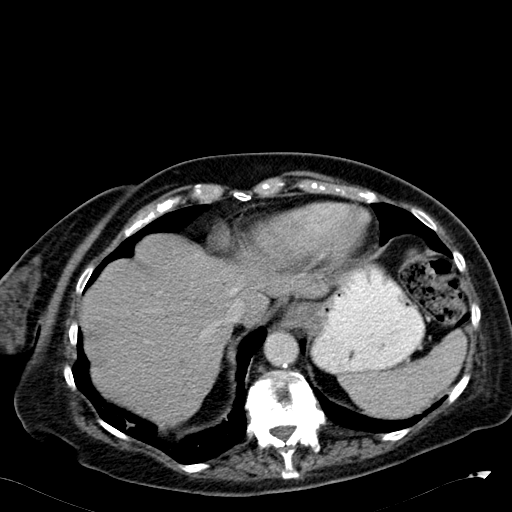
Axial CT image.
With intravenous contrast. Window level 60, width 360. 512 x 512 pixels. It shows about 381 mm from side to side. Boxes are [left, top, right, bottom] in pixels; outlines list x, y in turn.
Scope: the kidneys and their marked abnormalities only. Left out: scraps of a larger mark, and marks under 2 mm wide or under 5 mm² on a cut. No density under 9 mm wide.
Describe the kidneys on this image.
No kidney is on this slice, which lies less than 3 cm above the level of the kidneys.